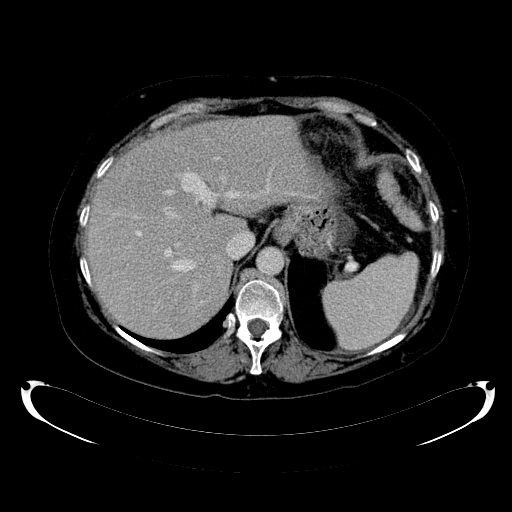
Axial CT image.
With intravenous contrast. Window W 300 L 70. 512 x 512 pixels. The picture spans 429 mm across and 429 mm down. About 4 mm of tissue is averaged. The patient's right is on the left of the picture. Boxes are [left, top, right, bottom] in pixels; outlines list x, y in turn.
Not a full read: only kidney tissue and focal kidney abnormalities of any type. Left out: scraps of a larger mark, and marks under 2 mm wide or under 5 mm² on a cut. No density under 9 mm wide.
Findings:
This slice is less than 3 cm above the level of the kidney and shows no kidney.